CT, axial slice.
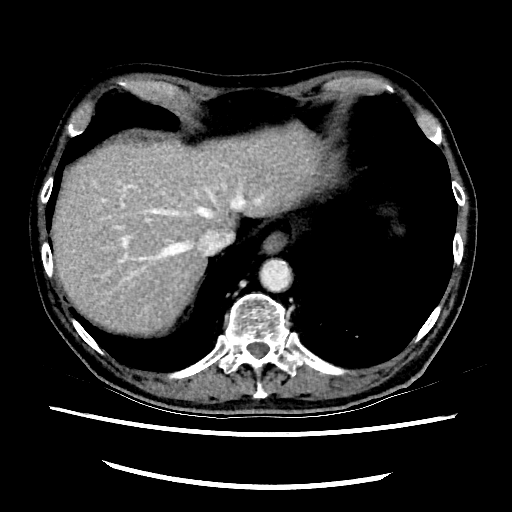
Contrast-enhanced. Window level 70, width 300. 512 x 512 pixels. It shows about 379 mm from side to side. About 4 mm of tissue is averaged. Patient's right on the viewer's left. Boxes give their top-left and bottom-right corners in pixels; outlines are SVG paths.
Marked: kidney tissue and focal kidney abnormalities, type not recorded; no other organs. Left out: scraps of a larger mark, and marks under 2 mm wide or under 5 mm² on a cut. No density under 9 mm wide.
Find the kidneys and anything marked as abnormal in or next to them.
This slice is about 5 cm above the level of the kidneys and shows no kidney.